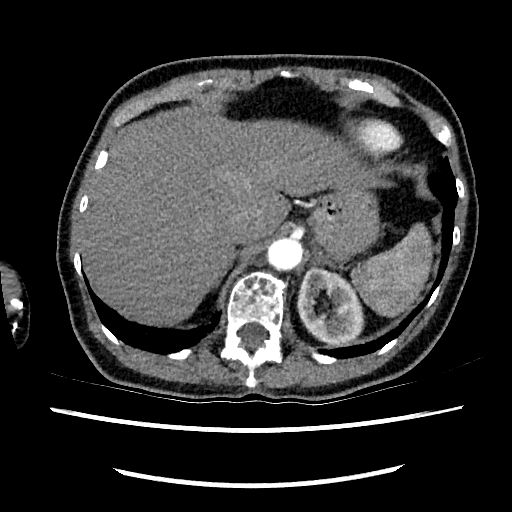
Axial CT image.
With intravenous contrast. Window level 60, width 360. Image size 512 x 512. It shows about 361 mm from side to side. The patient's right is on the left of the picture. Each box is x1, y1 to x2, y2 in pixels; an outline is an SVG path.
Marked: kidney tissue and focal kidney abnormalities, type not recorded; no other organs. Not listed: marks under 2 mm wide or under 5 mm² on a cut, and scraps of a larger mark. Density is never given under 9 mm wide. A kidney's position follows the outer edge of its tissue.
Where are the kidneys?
No right kidney on this image. Left kidney x1=297 y1=267 x2=364 y2=345; the slice crosses its upper pole.
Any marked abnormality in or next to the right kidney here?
No.
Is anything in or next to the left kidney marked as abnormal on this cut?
No. No focal abnormality is marked in the left kidney on this image.